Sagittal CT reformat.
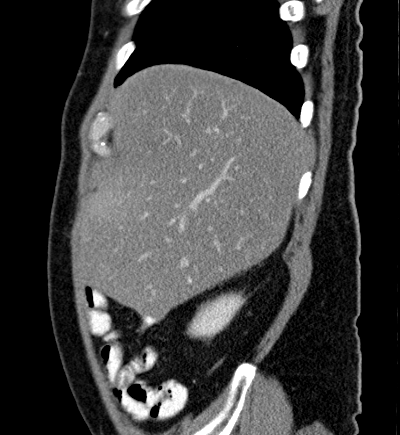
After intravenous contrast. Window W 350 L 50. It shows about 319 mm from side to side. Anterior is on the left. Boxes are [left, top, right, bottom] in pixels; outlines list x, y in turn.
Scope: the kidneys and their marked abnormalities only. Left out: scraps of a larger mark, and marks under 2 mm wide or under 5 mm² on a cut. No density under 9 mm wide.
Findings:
Right kidney tissue: outline [230, 295, 239, 296, 242, 303, 226, 324, 218, 332, 205, 337, 195, 337, 189, 333, 190, 324, 202, 307].
The right kidney shows no marked abnormality here.